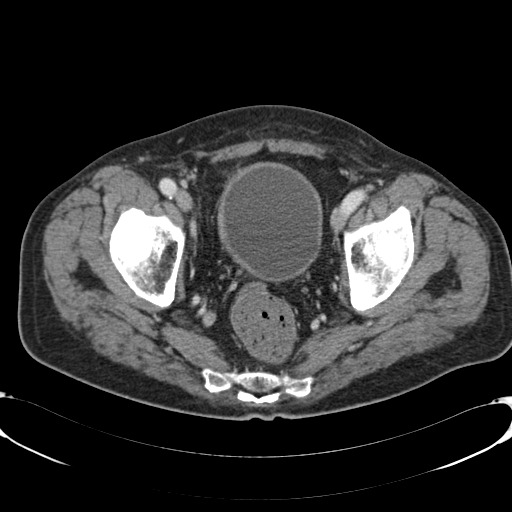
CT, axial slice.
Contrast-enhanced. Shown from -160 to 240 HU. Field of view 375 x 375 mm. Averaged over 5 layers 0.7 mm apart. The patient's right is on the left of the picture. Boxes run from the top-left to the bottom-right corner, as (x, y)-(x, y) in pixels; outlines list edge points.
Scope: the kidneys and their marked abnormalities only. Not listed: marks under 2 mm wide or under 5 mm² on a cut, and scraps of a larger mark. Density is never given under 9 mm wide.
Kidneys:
This slice is roughly 15 cm below the level of the kidneys and shows no kidney.